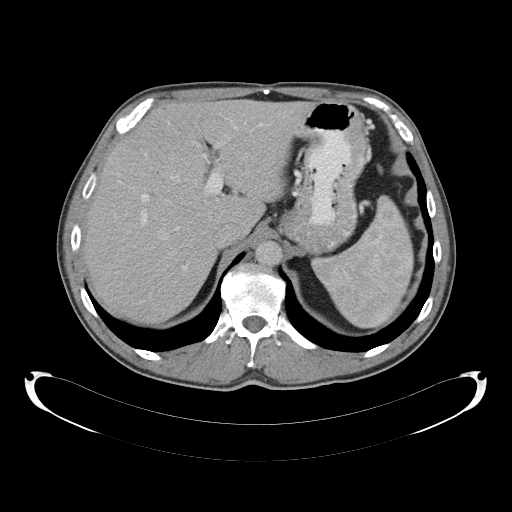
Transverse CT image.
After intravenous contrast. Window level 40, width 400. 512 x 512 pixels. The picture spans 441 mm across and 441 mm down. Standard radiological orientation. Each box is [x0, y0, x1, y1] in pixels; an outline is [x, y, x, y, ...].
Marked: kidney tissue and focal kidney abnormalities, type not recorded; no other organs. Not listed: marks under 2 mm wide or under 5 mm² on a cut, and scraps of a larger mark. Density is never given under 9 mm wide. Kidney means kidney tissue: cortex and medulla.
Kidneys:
No kidney is on this slice, which lies less than 3 cm above the level of the kidneys.